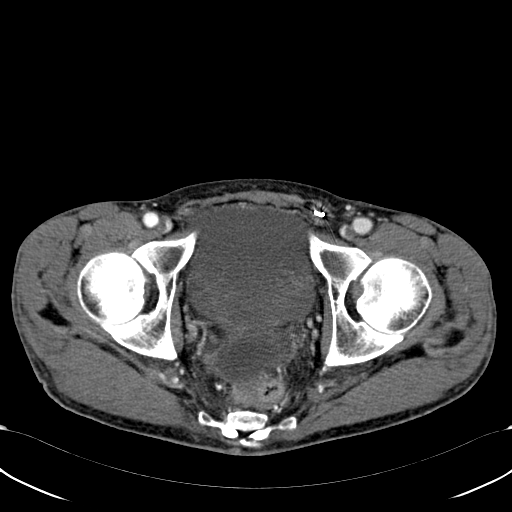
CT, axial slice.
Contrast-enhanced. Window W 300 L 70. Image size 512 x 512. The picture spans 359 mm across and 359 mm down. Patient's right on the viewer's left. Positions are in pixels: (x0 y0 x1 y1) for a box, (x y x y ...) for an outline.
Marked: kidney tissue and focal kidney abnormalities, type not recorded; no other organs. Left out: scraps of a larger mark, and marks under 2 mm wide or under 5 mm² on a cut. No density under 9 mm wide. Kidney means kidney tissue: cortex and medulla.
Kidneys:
The slice lies below the level of the kidney, by about 15 cm; no kidney tissue is cut.